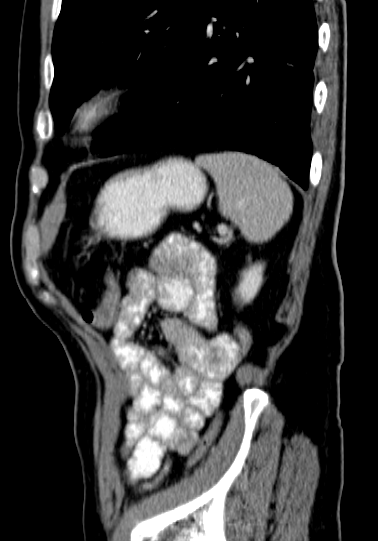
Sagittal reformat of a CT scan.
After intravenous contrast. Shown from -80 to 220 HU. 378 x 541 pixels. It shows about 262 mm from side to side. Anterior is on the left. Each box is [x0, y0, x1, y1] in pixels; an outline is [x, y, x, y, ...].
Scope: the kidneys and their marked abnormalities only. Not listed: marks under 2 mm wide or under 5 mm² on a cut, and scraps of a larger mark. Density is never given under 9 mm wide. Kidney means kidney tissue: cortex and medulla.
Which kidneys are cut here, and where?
Left kidney tissue: outline [255, 266, 262, 266, 263, 267, 261, 273, 259, 287, 254, 296, 251, 299, 242, 301, 239, 298, 239, 288, 241, 280, 243, 278, 245, 272, 248, 269].
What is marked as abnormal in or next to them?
No focal lesion is recorded in the left kidney on this cut.